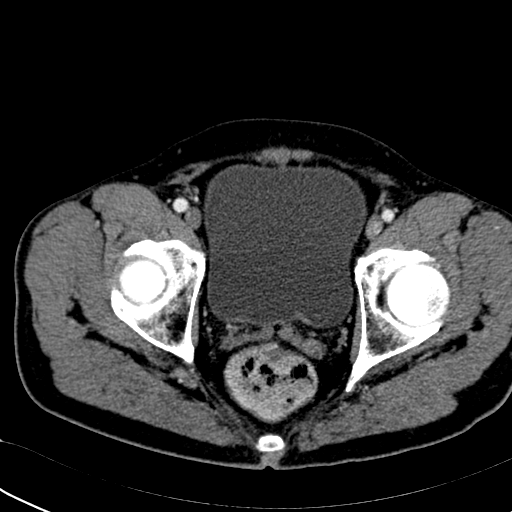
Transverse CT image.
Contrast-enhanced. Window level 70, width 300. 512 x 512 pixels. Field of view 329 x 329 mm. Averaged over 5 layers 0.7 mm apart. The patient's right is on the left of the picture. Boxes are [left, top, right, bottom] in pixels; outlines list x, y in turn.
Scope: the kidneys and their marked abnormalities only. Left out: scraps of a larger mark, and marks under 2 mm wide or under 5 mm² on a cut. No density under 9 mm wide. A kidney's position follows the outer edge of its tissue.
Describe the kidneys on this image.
No kidney is on this slice, which lies roughly 16 cm below the level of the kidney.